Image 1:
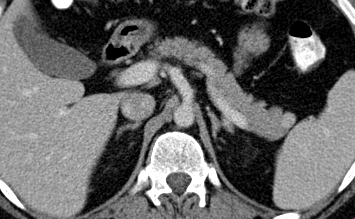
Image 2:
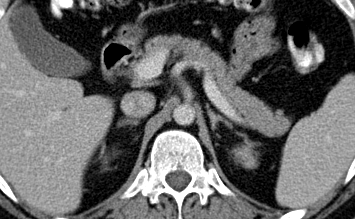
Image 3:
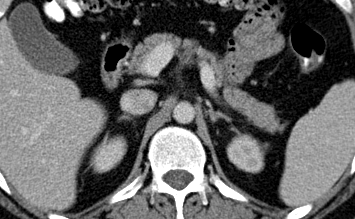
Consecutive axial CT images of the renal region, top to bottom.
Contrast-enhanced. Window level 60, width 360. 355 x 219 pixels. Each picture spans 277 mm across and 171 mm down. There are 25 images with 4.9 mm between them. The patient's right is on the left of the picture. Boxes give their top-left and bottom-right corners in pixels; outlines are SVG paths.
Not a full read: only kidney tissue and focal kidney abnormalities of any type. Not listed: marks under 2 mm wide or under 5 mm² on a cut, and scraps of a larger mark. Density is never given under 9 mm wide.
Left kidney: first seen on image 2. Right kidney: first seen on image 3. Image 3: right kidney x1=90 y1=136 x2=127 y2=173 and left kidney x1=226 y1=132 x2=265 y2=175. Images 1 to 3: no focal lesion recorded.
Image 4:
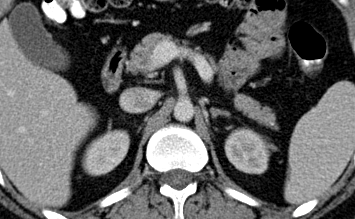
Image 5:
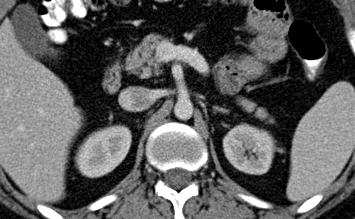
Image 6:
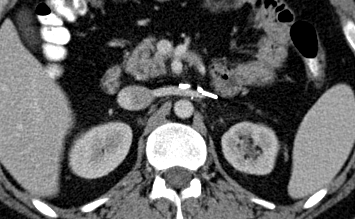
Image 4: right kidney x1=81 y1=129 x2=131 y2=177 and left kidney x1=223 y1=127 x2=271 y2=176. No focal lesion is marked on images 4 to 6.
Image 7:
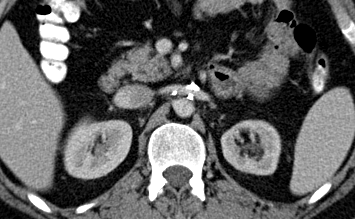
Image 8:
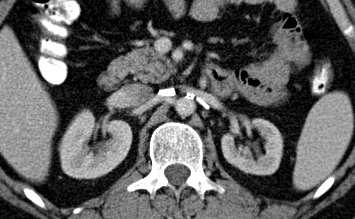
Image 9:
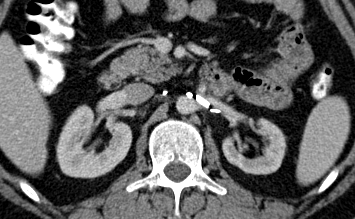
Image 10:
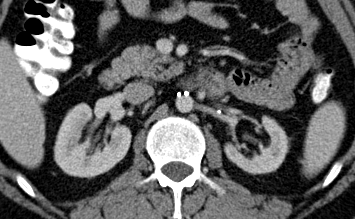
Image 8: right kidney x1=58 y1=107 x2=134 y2=182 and left kidney x1=219 y1=117 x2=286 y2=177. Images 7 to 10: no focal lesion recorded.
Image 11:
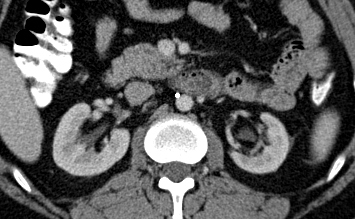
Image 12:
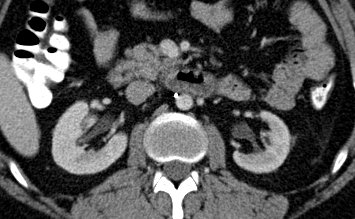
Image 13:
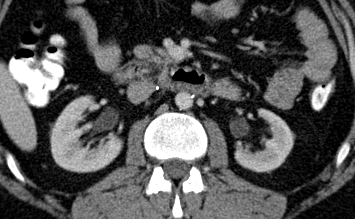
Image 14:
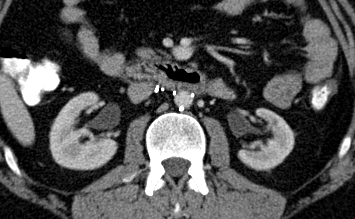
On image 13, right kidney x1=49 y1=94 x2=123 y2=173 and left kidney x1=233 y1=107 x2=296 y2=173. No focal lesion is marked on images 11 to 14.
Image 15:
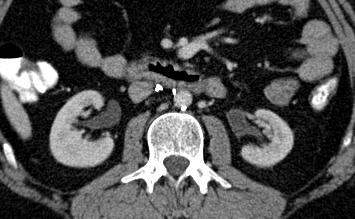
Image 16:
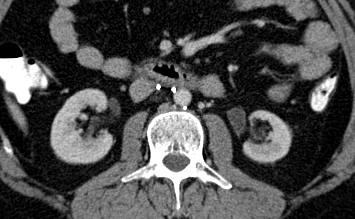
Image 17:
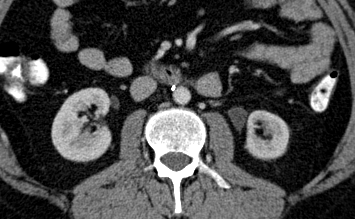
Image 15: right kidney x1=48 y1=89 x2=114 y2=168 and left kidney x1=240 y1=107 x2=296 y2=168. No focal lesion is marked on images 15 to 17.
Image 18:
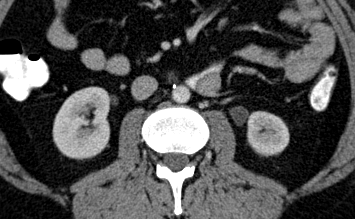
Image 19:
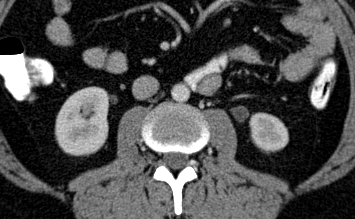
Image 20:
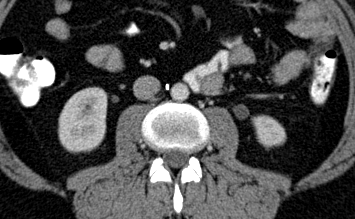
On image 19, right kidney x1=54 y1=85 x2=111 y2=158 and left kidney x1=249 y1=111 x2=291 y2=153. No focal lesion is marked on images 18 to 20.
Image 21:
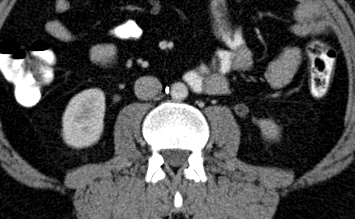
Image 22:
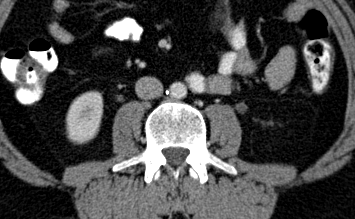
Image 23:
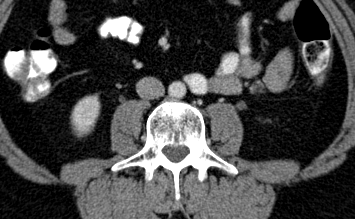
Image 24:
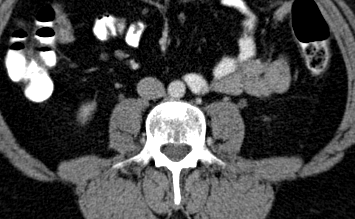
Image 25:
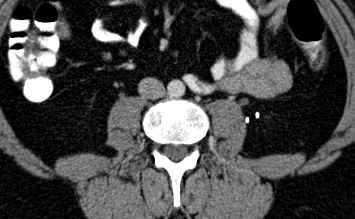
Images 21 to 25: no focal lesion recorded. Left kidney: last seen on image 21. Right kidney: last seen on image 24.
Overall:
Right kidney: about 12 cm long, about 150 mL of kidney tissue, no marked focal lesions.
The left kidney measures about 10 cm from pole to pole (tissue volume about 90 mL), with no marked focal lesions.